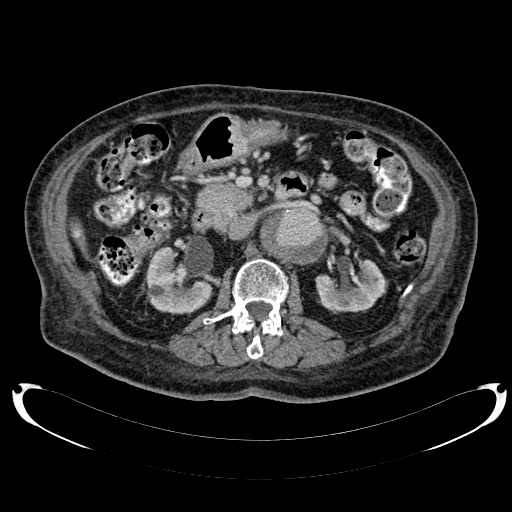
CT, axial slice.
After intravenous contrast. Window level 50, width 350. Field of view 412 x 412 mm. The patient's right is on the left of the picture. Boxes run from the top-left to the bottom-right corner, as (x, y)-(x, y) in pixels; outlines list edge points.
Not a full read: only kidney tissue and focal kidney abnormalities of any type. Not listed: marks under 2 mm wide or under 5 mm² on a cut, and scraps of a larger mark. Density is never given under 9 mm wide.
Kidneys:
Right kidney tissue: outline (168, 247) (174, 255) (174, 266) (172, 270) (175, 273) (175, 286) (177, 288) (188, 288) (197, 281) (204, 281) (210, 284) (212, 287) (212, 294) (209, 300) (202, 307) (194, 312) (171, 313) (167, 311) (162, 311) (156, 308) (149, 299) (148, 294) (154, 297) (160, 297) (165, 291) (163, 288) (157, 285) (153, 285) (148, 288) (146, 277) (153, 256) (159, 250); the slice crosses its middle third. Left kidney tissue: outline (364, 260) (370, 260) (374, 262) (378, 266) (380, 271) (383, 273) (386, 286) (387, 283) (387, 288) (385, 288) (384, 295) (380, 297) (372, 307) (367, 311) (363, 312) (336, 312) (324, 307) (321, 302) (321, 299) (318, 296) (317, 277) (322, 275) (331, 277) (336, 282) (340, 290) (349, 290) (353, 287) (360, 287) (362, 285) (362, 283) (359, 263), cut through its middle third.
13 x 10 mm lesion of the right kidney, lateral part, at (147, 284)-(166, 298); about 10 HU inside, close to water in density. Lesion of the left kidney, at (373, 277)-(379, 283); under 5 mm on this cut.